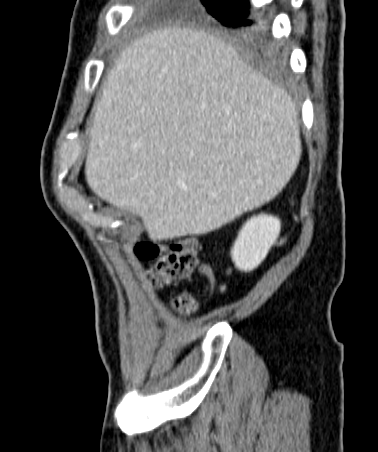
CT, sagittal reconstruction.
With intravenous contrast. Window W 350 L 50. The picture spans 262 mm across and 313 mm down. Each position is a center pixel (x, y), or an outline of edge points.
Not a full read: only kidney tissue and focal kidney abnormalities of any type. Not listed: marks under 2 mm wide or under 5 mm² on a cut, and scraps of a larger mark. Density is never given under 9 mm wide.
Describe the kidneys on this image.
Right kidney tissue: outline (256, 216) (271, 216) (276, 221) (277, 230) (279, 232) (277, 240) (267, 250) (265, 255) (256, 266) (253, 268) (239, 268) (234, 262) (231, 255) (233, 248) (233, 241).
No lesion is recorded in the right kidney on this cut.